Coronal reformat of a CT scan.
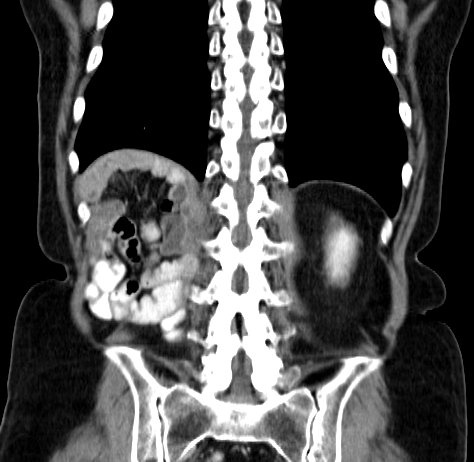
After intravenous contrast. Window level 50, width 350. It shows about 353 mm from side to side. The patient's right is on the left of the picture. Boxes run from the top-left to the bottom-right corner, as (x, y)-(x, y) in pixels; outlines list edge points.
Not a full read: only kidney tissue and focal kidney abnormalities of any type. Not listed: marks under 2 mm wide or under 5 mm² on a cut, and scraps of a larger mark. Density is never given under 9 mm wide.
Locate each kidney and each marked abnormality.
The right kidney is not seen on this cut. Left kidney (329, 226)-(357, 278).
The left kidney shows no marked focal lesion here.